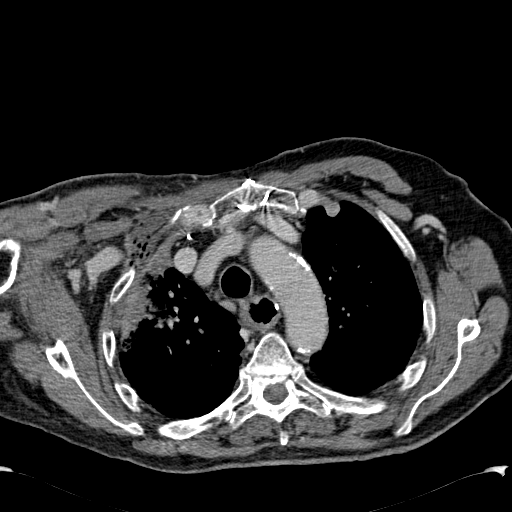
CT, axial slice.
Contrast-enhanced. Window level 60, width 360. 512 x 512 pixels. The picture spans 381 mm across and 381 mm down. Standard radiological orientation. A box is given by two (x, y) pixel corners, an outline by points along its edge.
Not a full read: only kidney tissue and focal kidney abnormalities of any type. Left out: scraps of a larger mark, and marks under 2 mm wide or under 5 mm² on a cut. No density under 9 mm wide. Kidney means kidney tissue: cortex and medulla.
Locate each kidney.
This slice is roughly 20 cm above the level of the kidneys and shows no kidney.
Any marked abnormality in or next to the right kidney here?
No.
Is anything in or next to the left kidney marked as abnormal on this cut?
No.